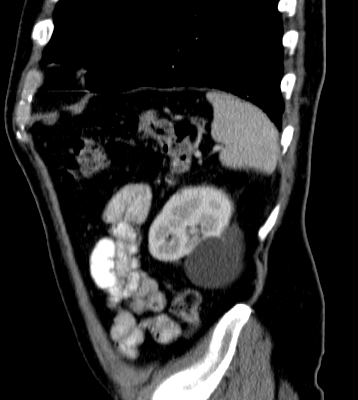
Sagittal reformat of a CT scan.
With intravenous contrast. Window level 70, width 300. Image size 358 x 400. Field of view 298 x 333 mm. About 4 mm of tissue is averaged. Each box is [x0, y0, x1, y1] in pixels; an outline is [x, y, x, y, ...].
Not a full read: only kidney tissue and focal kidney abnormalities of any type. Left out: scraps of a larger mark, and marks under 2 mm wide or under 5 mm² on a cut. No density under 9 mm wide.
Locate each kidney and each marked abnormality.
Left kidney tissue: outline [193, 186, 212, 186, 229, 195, 232, 209, 229, 220, 230, 225, 222, 231, 220, 237, 209, 236, 199, 242, 190, 251, 186, 258, 181, 258, 173, 264, 164, 263, 153, 256, 150, 249, 149, 233, 152, 225, 159, 213, 174, 194, 181, 193, 183, 191, 183, 188].
Left renal focal abnormality, at [177, 188, 184, 195]; smaller than 5 mm in this plane. 61 x 46 mm focal abnormality of the left kidney, posterior part, outline [229, 225, 238, 225, 244, 233, 245, 245, 243, 252, 242, 273, 238, 279, 230, 286, 226, 286, 219, 289, 207, 289, 196, 286, 185, 274, 185, 261, 190, 250, 198, 242, 208, 236, 219, 237, 221, 231]; about 10 HU inside, near water density.
Impression: two marked focal abnormalities on this image.